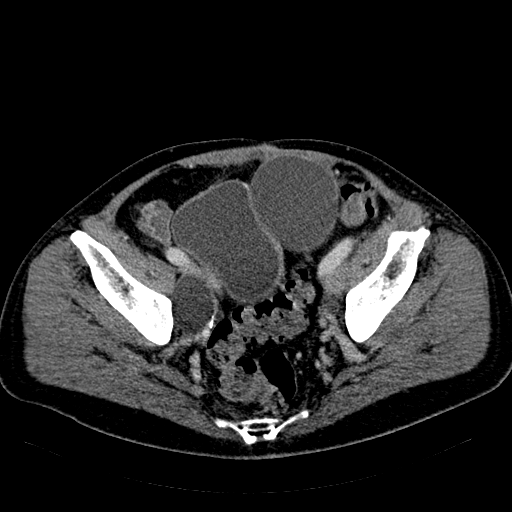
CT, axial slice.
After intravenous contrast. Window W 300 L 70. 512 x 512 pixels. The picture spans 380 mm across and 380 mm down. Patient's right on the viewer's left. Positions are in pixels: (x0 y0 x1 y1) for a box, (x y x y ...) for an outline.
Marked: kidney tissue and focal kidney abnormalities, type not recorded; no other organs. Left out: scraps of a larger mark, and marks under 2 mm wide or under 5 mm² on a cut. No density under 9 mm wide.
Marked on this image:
This slice is about 11 cm below the level of the kidneys and shows no kidney.